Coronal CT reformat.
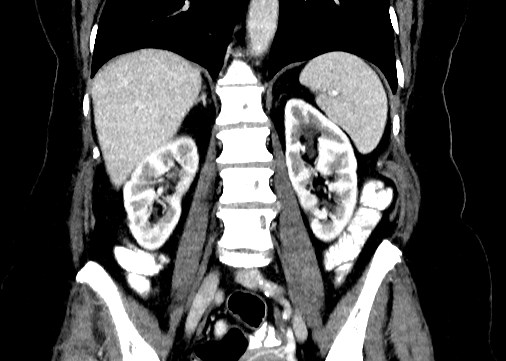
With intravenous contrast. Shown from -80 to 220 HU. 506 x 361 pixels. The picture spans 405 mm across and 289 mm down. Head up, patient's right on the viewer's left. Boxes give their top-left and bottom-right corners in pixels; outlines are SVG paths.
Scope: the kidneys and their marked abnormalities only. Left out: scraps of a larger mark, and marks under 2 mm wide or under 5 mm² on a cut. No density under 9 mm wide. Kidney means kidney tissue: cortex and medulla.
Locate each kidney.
Right kidney tissue: x1=121 y1=135 x2=201 y2=253. Left kidney x1=283 y1=96 x2=360 y2=243.
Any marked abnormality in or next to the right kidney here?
Yes. 7 by 5 mm focal lesion of the right kidney, lateral lower pole, at x1=125 y1=217 x2=133 y2=227.
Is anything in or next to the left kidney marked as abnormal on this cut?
No. No focal abnormality is marked in the left kidney on this image.